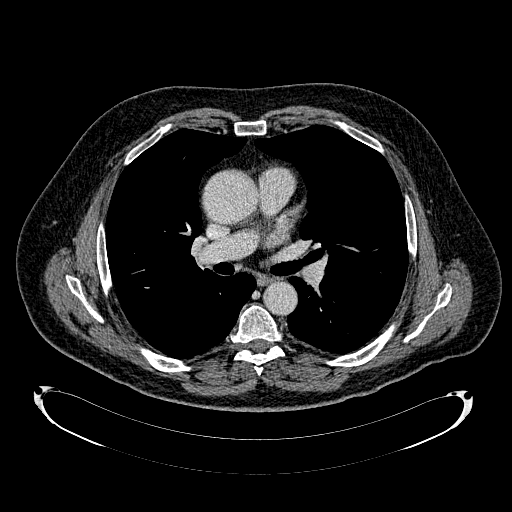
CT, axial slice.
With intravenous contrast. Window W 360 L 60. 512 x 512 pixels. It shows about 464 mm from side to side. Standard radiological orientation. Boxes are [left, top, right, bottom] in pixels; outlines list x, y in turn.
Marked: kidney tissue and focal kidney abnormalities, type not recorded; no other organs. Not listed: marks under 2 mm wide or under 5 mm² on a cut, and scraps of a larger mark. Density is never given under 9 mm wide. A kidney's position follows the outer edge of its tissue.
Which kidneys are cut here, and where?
This slice is about 15 cm above the level of the kidneys and shows no kidney.
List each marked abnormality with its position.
None.